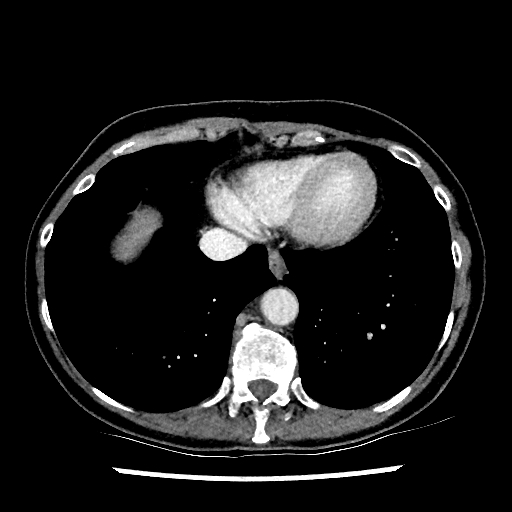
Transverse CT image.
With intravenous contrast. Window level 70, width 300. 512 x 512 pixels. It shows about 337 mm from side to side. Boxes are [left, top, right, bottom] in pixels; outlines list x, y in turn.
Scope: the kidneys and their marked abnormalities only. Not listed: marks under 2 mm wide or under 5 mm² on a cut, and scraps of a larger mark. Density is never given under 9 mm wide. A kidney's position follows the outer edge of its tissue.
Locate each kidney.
No kidney is on this slice, which lies about 4 cm above the level of the kidneys.
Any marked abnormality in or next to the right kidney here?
No.
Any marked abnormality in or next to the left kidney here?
No.